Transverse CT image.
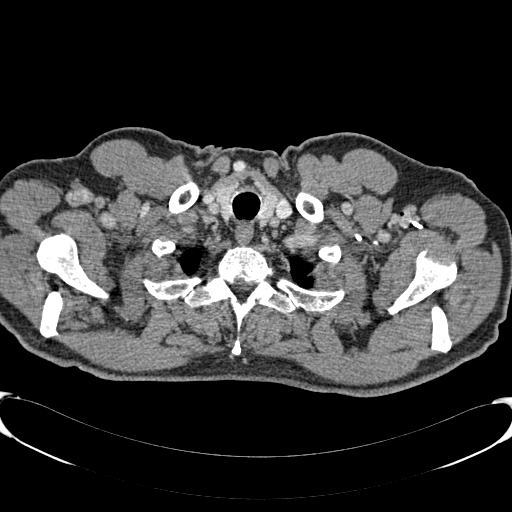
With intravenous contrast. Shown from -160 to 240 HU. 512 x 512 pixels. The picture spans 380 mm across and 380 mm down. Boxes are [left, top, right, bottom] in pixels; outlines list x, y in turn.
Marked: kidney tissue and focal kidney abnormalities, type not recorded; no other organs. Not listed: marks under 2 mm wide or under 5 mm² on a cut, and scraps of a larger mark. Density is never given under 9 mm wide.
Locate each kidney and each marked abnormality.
No kidney is on this slice, which lies roughly 27 cm above the level of the kidneys.